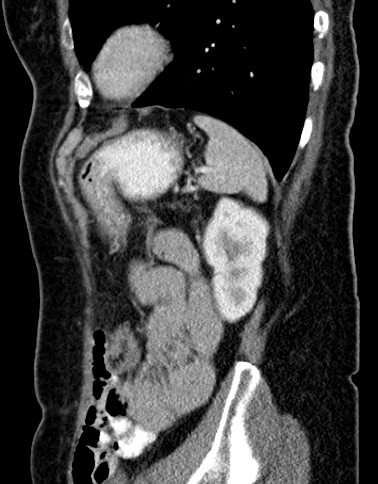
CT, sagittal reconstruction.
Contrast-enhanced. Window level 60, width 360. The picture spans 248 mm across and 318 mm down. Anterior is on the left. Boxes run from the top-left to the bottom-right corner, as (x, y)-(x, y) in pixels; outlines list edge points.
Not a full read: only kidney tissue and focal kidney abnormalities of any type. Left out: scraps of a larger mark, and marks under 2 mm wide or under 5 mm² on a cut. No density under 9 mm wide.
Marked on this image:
Left kidney tissue: outline (225, 198) (234, 200) (245, 208) (252, 209) (268, 223) (268, 230) (266, 235) (267, 250) (266, 256) (263, 260) (263, 273) (261, 276) (261, 284) (257, 291) (256, 299) (247, 313) (235, 321) (227, 320) (222, 315) (219, 309) (213, 288) (214, 269) (208, 262) (204, 252) (205, 230) (214, 214) (214, 210) (221, 200).
No abnormality is recorded in the left kidney on this cut.